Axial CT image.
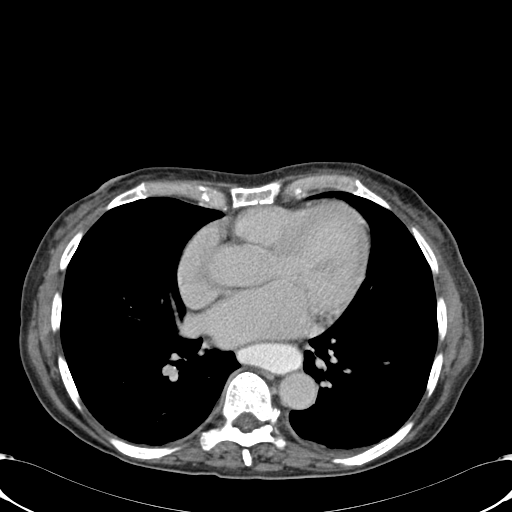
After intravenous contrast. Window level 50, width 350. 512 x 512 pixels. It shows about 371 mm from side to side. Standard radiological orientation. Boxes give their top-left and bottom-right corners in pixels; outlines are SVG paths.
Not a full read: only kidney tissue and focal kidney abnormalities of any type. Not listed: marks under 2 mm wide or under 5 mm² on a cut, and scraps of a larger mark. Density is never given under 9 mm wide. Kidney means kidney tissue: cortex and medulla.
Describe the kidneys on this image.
This slice is about 14 cm above the level of the kidneys and shows no kidney.